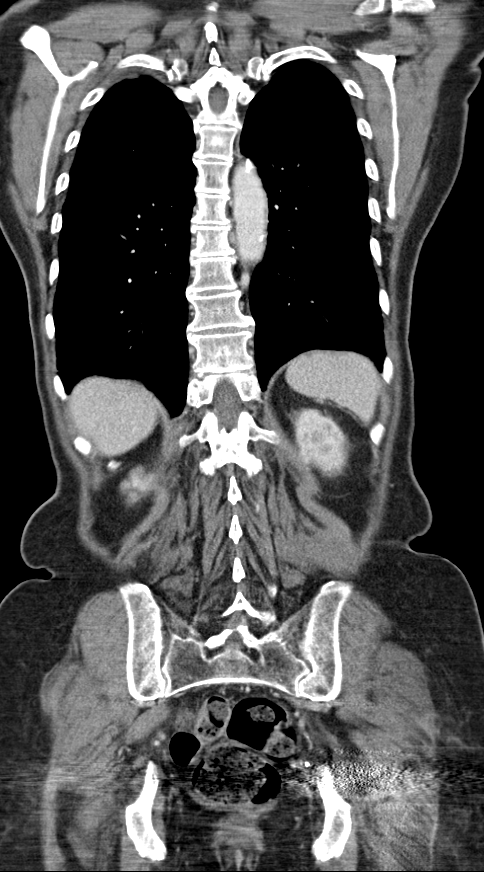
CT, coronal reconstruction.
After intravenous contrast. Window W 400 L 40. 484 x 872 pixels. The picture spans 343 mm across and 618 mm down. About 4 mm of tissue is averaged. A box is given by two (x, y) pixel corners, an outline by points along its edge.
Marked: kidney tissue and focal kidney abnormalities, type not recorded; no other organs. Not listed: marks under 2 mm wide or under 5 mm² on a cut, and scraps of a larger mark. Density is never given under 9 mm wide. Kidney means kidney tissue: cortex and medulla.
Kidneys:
Right kidney tissue: (119, 465)-(154, 503). Left kidney (293, 407)-(349, 478).
No focal abnormality is marked in either kidney on this image.